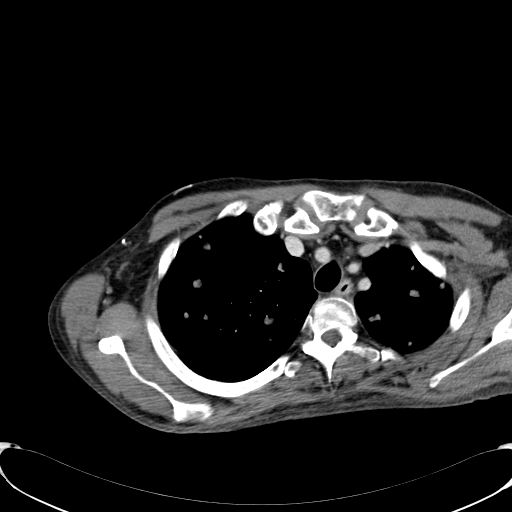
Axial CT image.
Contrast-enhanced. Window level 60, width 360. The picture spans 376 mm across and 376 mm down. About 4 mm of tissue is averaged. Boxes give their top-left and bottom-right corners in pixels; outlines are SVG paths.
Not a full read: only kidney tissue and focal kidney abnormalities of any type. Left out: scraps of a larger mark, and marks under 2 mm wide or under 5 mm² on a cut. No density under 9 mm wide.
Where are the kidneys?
No kidney is on this slice, which lies about 22 cm above the level of the kidneys.
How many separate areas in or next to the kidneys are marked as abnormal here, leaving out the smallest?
None.